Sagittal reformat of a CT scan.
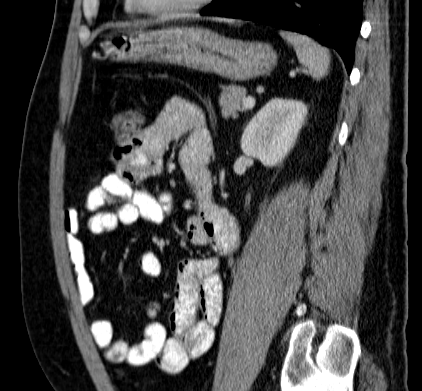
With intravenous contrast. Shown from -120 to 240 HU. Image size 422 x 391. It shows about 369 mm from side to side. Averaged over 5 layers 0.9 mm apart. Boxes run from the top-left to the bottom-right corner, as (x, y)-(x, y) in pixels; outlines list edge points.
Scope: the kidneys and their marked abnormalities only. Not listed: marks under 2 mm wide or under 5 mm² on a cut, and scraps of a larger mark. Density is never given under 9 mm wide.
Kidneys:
Left kidney tissue: (239, 96)-(308, 169).
The left kidney shows no marked focal abnormality here.